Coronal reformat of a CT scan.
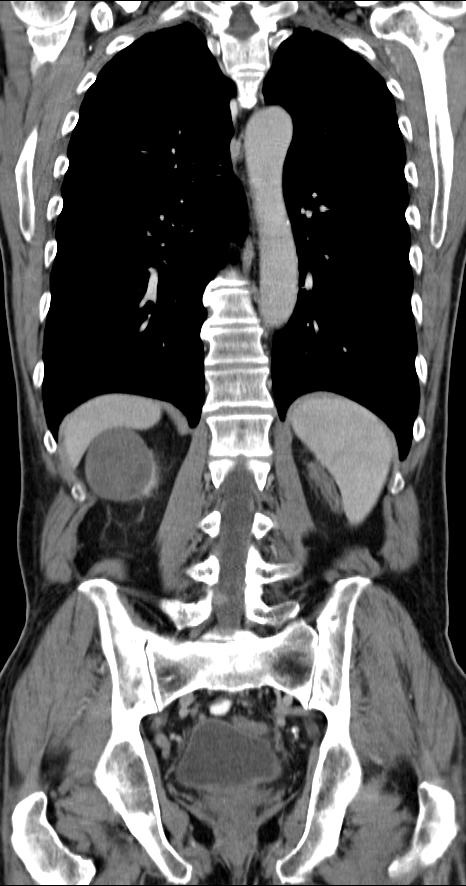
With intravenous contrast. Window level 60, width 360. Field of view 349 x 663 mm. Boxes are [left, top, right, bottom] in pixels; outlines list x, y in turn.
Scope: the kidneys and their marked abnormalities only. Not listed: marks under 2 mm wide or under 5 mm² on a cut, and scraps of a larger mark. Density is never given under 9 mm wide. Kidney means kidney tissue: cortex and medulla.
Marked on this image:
Right kidney tissue: [138, 454, 158, 496]. The left kidney is not seen on this cut.
| Finding | Site and notes | Size | Density | Location |
|---|---|---|---|---|
| abnormality, right kidney | - | 57 mm | attenuation near 35 HU, lower than the kidney tissue beside it (about 85 HU) | outline [111, 427, 133, 427, 135, 429, 135, 432, 141, 438, 147, 448, 152, 452, 152, 467, 148, 484, 138, 494, 124, 500, 113, 500, 100, 497, 92, 489, 88, 483, 86, 476, 86, 462, 88, 455, 86, 448, 88, 444, 99, 433] |